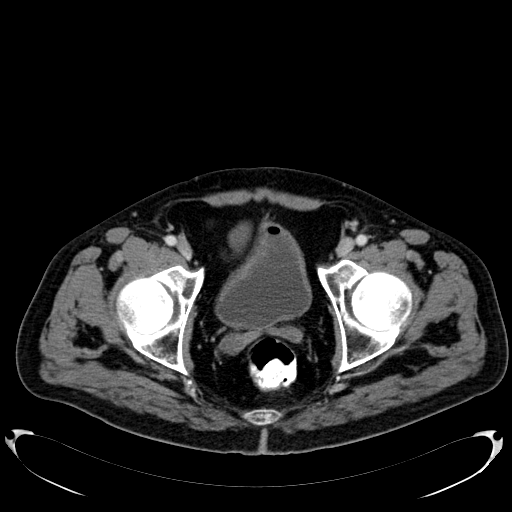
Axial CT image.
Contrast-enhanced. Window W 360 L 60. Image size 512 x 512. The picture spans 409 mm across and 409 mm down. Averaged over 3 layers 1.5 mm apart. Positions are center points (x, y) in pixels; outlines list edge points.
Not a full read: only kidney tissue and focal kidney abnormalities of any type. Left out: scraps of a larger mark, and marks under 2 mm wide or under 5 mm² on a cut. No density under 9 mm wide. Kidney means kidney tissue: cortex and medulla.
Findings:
The slice lies below the level of the kidneys, by about 17 cm; no kidney tissue is cut.